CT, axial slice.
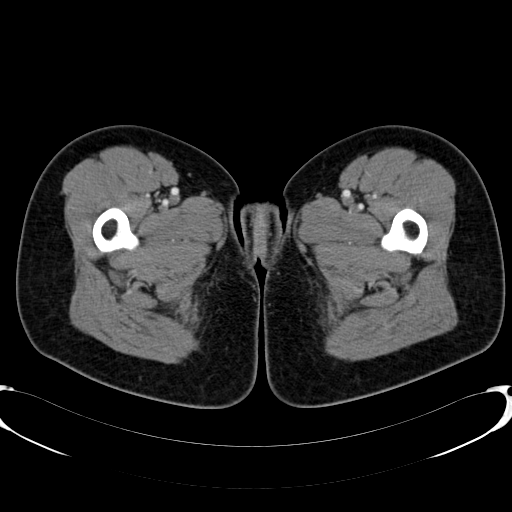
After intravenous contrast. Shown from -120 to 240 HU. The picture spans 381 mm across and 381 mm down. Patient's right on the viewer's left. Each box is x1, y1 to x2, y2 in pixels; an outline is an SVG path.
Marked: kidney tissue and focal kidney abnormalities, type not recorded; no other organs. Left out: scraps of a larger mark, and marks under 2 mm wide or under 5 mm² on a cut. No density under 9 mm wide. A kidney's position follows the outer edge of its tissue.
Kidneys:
No kidney is on this slice, which lies roughly 22 cm below the level of the kidneys.